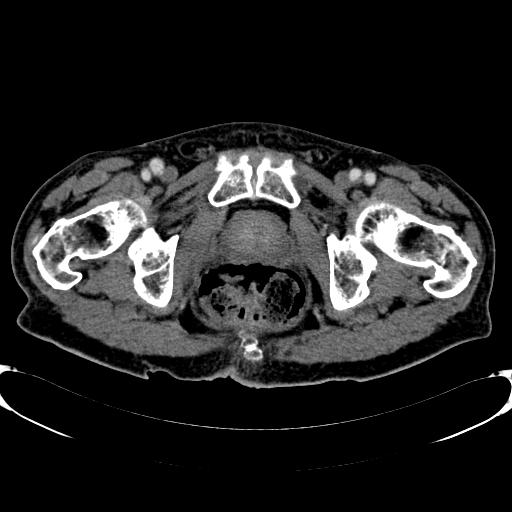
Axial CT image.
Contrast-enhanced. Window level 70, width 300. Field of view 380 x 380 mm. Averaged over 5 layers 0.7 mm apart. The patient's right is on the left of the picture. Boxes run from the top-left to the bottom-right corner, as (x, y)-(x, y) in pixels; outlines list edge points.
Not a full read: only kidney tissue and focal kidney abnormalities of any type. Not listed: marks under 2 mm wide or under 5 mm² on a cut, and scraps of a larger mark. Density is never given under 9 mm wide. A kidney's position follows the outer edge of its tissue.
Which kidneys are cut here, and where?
No kidney is on this slice, which lies roughly 22 cm below the level of the kidneys.
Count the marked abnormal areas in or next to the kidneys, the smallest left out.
None.